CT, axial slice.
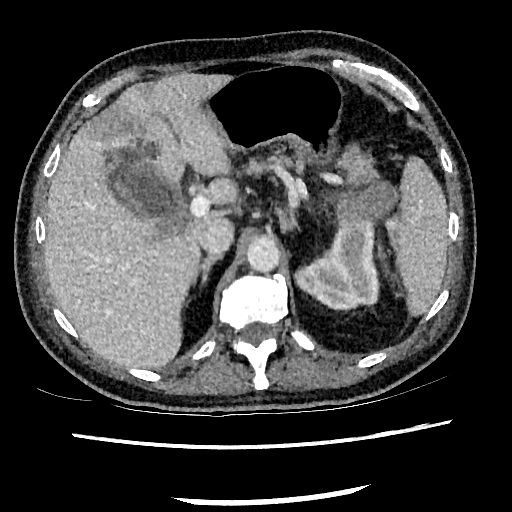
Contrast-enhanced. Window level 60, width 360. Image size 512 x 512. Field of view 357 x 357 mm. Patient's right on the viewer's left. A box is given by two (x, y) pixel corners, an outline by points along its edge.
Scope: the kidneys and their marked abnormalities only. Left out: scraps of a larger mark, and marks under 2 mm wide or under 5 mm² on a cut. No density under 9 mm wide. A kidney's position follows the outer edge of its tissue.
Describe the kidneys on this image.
The right kidney is not seen on this cut. Left kidney tissue: outline (336, 214) (345, 222) (352, 222) (357, 220) (374, 220) (373, 231) (375, 234) (375, 244) (373, 253) (373, 262) (378, 272) (379, 299) (374, 305) (359, 305) (358, 307) (347, 312) (335, 311) (328, 308) (314, 297) (304, 292) (296, 283) (296, 273) (302, 267) (306, 266) (323, 255) (333, 243) (337, 231) (337, 224) (335, 219).
The left kidney has a focal lesion of 4.4 x 2.4 cm, anterior part, at (334, 183)-(397, 223); mean about 60 HU, darker than the nearby kidney tissue (about 110 HU).